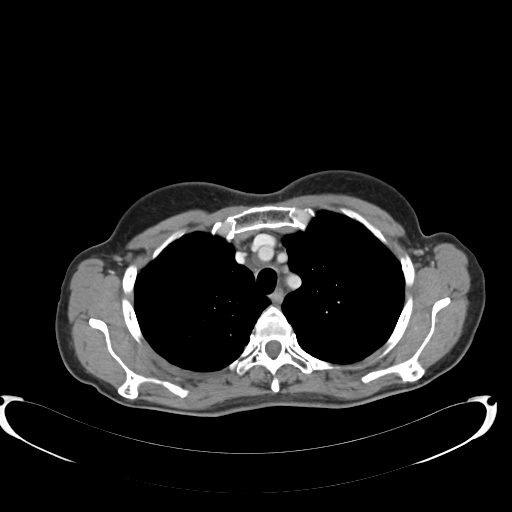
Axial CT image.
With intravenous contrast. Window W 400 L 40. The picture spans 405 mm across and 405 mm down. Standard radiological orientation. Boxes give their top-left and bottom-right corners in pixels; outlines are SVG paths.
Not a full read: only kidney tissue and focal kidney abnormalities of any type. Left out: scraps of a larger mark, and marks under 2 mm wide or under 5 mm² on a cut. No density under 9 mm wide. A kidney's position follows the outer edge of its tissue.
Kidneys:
This slice is about 21 cm above the level of the kidney and shows no kidney.